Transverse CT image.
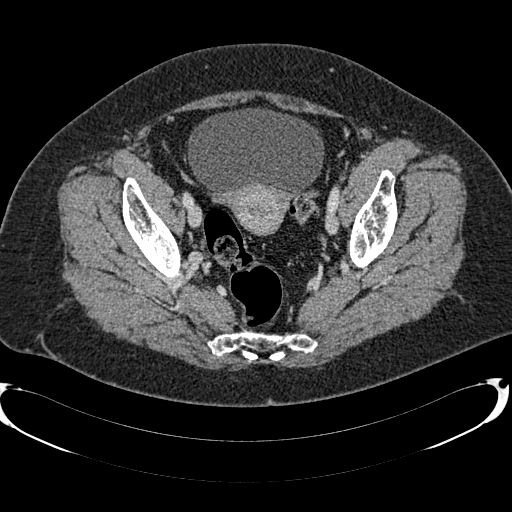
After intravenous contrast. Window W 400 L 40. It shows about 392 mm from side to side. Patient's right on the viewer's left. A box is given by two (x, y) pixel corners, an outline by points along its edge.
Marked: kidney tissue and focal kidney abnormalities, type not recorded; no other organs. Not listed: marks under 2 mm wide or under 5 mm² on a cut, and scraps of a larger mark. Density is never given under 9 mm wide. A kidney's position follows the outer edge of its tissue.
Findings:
The slice lies below the level of the kidneys, by about 12 cm; no kidney tissue is cut.